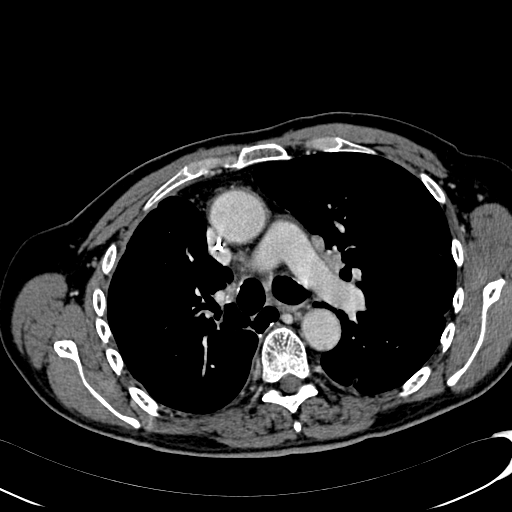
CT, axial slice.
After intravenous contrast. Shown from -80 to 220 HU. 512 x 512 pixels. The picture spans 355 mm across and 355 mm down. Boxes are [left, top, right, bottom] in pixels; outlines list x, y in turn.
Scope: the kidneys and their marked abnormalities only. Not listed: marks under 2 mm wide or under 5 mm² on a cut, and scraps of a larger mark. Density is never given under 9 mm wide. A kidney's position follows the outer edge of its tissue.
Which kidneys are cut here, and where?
No kidney is on this slice, which lies roughly 16 cm above the level of the kidneys.
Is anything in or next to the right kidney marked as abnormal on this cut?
No.
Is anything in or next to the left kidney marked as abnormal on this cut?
No.